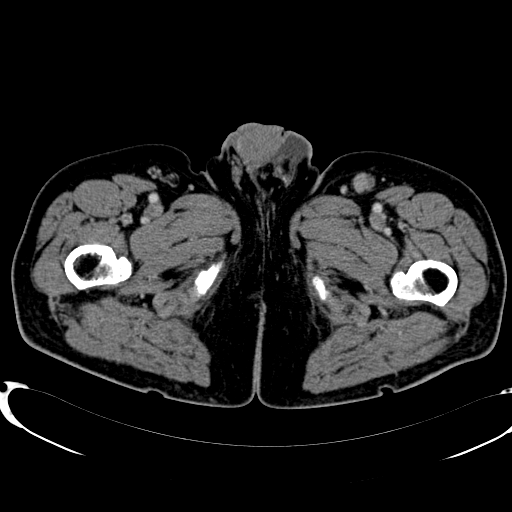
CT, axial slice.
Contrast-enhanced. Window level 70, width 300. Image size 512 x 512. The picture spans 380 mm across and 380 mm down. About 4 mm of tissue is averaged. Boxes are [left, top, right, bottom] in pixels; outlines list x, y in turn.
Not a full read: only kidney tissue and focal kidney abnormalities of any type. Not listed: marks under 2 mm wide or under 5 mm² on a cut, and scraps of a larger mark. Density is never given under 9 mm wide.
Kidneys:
The slice lies below the level of the kidney, by roughly 22 cm; no kidney tissue is cut.